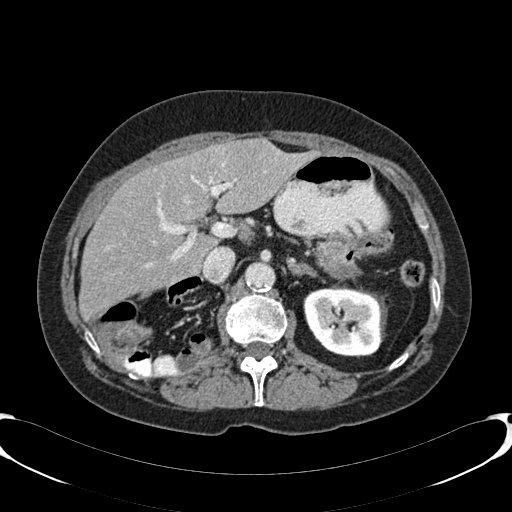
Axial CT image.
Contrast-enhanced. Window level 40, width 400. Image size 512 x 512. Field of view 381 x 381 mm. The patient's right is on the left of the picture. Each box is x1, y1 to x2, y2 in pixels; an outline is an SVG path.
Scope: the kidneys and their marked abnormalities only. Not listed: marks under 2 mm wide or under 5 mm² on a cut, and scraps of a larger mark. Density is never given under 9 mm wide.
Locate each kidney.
No right kidney on this image. The left renal parenchyma is at x1=303 y1=287 x2=384 y2=358; the slice crosses its upper third.
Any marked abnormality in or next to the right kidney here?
No.
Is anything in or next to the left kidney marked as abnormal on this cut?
No. The left kidney shows no marked focal abnormality here.